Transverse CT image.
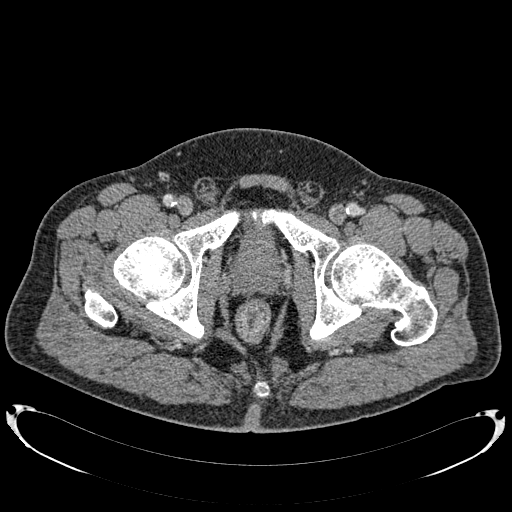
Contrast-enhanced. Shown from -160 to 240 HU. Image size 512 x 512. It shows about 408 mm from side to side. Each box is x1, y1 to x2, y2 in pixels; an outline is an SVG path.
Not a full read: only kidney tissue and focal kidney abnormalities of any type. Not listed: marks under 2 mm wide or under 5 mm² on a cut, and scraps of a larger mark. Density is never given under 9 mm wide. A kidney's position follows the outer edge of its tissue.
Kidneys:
This slice is about 15 cm below the level of the kidneys and shows no kidney.